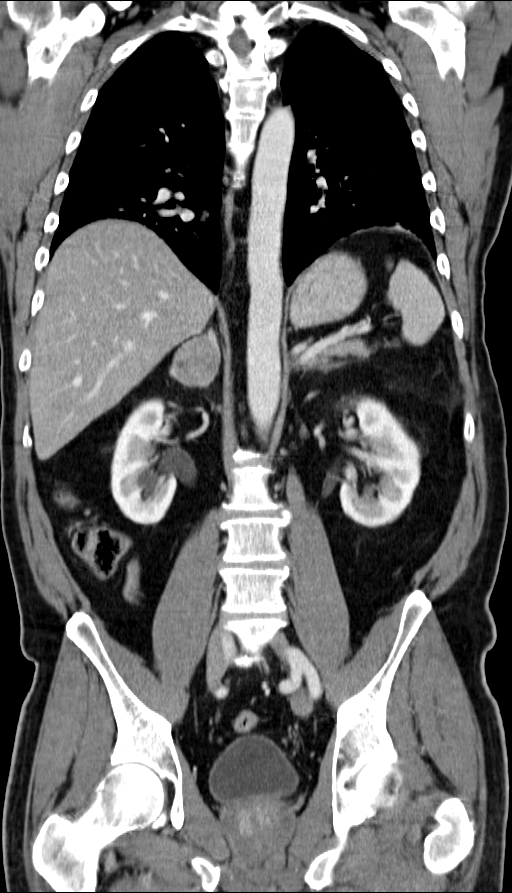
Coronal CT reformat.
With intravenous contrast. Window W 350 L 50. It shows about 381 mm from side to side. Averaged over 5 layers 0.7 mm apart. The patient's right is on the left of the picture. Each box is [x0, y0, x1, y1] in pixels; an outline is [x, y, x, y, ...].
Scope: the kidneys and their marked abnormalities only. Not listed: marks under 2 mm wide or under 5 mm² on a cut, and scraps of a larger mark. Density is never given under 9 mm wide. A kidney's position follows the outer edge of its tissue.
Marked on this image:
Right kidney tissue: [110, 399, 178, 528]. Left kidney tissue: [338, 397, 422, 530].
No focal abnormality is marked in either kidney on this image.